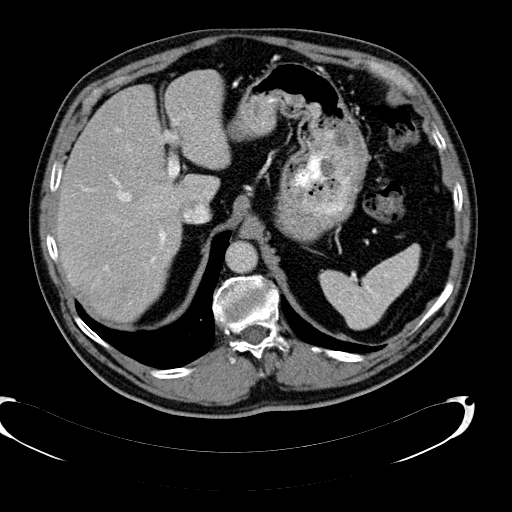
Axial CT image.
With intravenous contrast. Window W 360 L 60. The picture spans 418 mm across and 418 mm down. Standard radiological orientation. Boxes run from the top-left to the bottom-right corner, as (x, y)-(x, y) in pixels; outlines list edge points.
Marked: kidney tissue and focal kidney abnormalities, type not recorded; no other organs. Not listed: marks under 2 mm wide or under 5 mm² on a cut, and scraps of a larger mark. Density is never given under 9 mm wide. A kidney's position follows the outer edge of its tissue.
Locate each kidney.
This slice is roughly 3 cm above the level of the kidneys and shows no kidney.
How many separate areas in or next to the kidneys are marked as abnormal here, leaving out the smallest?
None.